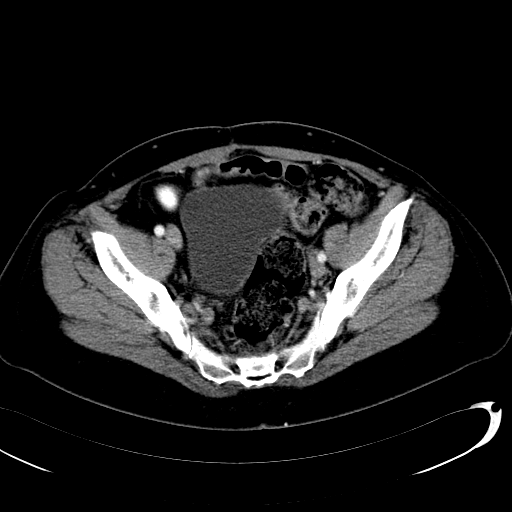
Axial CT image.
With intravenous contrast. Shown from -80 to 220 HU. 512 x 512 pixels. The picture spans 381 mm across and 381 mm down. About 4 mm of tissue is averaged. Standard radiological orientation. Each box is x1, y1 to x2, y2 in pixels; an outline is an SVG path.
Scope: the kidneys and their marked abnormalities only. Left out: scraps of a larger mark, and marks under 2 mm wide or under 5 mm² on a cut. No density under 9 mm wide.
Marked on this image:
No kidney is on this slice, which lies about 9 cm below the level of the kidneys.